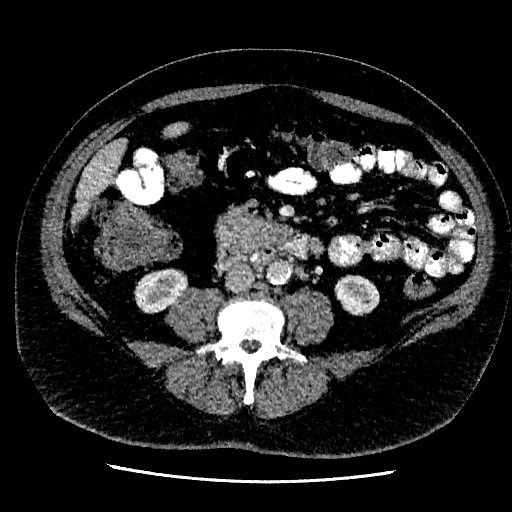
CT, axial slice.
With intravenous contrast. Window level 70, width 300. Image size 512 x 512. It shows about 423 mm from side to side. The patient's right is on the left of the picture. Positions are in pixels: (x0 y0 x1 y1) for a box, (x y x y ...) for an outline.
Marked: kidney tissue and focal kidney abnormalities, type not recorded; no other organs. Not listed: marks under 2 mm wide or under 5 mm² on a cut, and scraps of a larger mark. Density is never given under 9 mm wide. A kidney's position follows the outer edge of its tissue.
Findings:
Right kidney (134 268 189 315); the slice crosses its lower third. Left kidney tissue: (333 274 382 317), at the level of its lower third.
No focal abnormality is recorded in either kidney on this cut.